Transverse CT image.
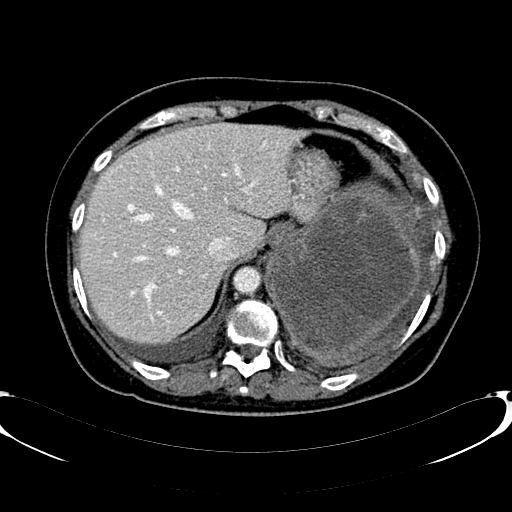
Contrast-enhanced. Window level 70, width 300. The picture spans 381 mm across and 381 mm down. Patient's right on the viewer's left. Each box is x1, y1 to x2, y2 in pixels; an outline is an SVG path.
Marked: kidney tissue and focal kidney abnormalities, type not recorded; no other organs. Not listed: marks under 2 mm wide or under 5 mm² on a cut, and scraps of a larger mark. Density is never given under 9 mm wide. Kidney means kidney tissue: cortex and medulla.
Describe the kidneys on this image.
No kidney is on this slice, which lies less than 3 cm above the level of the kidneys.